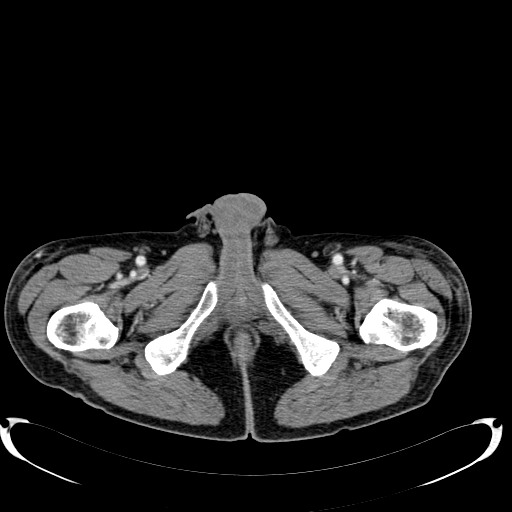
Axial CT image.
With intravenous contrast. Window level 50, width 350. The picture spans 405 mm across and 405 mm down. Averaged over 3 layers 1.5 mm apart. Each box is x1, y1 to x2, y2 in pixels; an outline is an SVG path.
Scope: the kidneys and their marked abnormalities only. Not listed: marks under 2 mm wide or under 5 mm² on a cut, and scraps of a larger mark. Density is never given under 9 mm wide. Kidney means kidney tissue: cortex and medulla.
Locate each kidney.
No kidney is on this slice, which lies roughly 21 cm below the level of the kidney.
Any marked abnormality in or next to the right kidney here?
No.
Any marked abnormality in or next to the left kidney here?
No.